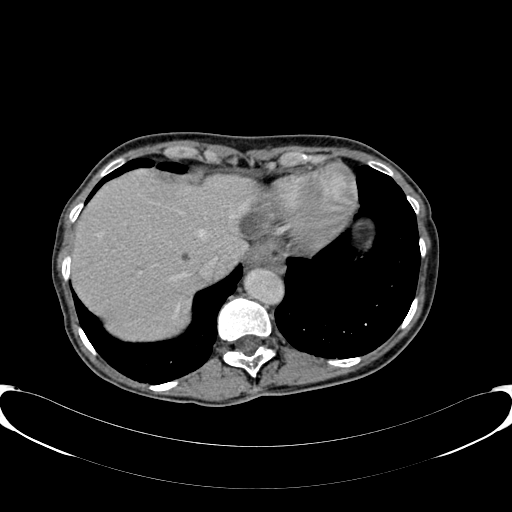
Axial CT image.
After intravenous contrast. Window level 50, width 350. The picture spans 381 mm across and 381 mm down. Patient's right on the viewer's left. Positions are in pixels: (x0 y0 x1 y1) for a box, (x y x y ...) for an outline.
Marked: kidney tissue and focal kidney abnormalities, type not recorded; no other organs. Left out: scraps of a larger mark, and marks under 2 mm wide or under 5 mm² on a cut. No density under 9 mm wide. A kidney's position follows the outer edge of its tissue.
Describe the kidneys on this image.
No kidney is on this slice, which lies about 3 cm above the level of the kidneys.